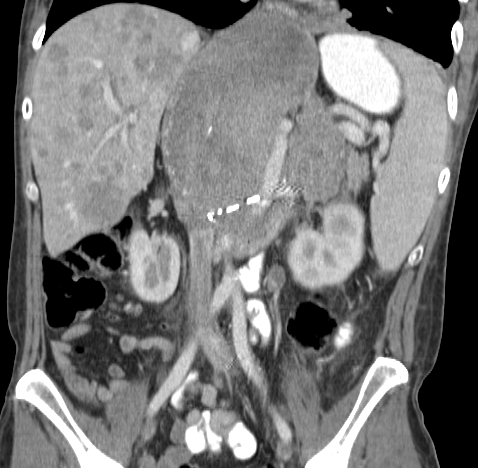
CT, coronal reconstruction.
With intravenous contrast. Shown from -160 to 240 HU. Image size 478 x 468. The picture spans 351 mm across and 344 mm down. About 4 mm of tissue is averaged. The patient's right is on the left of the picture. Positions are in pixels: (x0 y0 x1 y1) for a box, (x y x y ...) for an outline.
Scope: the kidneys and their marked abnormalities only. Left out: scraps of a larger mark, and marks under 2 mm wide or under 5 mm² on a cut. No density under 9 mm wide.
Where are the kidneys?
The right renal parenchyma is at (128 228 182 304). The left renal parenchyma is at (287 203 365 288).
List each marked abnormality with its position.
No focal lesion is recorded in either kidney on this cut.